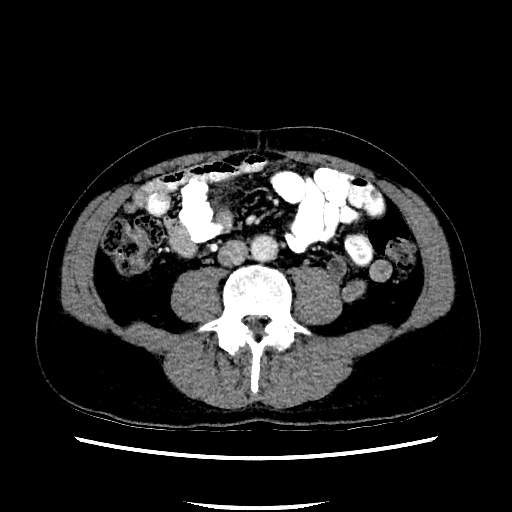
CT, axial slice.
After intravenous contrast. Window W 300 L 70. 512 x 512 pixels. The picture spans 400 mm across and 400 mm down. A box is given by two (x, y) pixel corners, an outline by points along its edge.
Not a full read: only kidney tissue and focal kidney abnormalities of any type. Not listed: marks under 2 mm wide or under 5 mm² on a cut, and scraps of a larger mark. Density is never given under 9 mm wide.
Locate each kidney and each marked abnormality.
The slice lies below the level of the kidneys, by roughly 3 cm; no kidney tissue is cut.